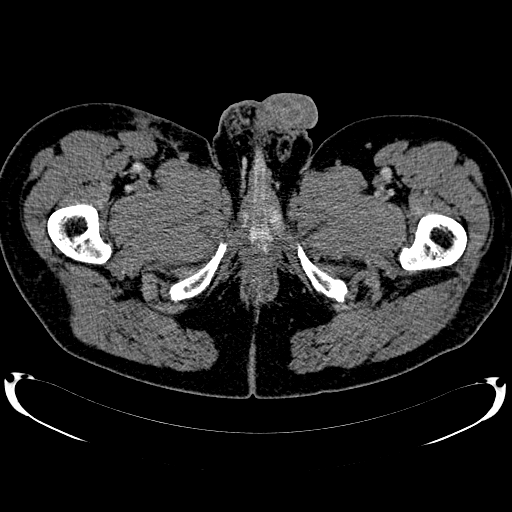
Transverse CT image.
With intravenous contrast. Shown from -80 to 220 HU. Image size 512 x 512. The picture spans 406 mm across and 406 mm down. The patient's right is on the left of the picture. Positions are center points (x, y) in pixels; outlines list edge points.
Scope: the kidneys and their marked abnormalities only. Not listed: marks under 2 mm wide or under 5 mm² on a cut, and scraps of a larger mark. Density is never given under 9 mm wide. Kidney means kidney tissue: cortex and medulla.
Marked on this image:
No kidney is on this slice, which lies roughly 25 cm below the level of the kidneys.